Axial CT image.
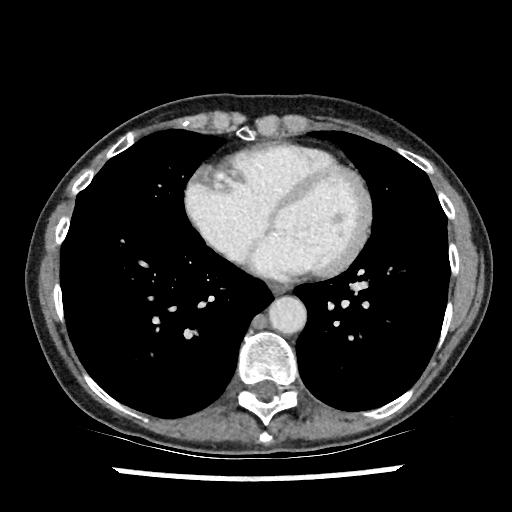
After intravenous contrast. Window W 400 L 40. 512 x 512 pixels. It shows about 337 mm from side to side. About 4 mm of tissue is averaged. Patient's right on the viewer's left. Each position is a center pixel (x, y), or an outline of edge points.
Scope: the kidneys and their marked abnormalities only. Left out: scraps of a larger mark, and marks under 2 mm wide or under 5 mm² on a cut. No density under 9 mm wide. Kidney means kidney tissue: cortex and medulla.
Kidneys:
No kidney is on this slice, which lies roughly 8 cm above the level of the kidneys.